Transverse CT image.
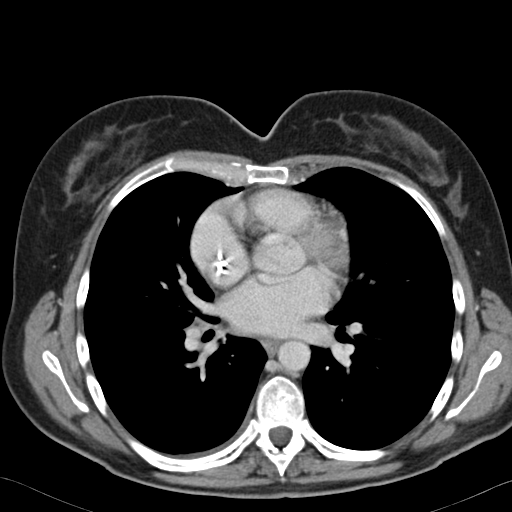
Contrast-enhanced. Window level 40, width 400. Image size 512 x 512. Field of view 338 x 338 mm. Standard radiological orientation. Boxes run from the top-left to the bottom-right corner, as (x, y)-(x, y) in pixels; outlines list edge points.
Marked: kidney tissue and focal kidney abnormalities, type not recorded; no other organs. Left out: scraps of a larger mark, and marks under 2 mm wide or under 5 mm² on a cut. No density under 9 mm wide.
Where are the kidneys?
This slice is roughly 10 cm above the level of the kidneys and shows no kidney.
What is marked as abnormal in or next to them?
None.